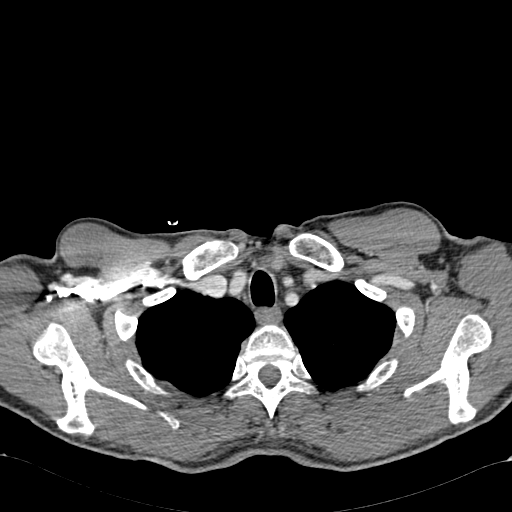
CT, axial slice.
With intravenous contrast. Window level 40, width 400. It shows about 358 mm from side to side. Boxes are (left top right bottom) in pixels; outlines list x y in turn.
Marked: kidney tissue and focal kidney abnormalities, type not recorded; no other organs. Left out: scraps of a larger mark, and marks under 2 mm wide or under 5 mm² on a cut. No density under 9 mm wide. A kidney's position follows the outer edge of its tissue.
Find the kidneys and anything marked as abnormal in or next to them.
No kidney is on this slice, which lies roughly 25 cm above the level of the kidney.